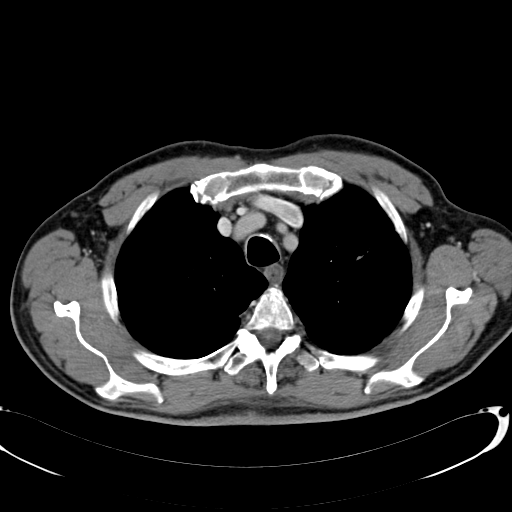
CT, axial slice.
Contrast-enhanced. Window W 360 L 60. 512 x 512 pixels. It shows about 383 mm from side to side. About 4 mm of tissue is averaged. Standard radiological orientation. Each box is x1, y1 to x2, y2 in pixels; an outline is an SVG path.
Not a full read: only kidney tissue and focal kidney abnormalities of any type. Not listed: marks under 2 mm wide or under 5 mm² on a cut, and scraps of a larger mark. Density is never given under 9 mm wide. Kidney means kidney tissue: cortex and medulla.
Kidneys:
This slice is about 26 cm above the level of the kidneys and shows no kidney.